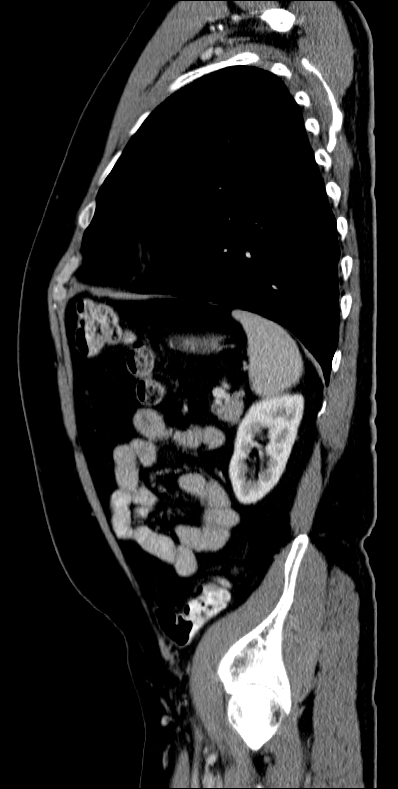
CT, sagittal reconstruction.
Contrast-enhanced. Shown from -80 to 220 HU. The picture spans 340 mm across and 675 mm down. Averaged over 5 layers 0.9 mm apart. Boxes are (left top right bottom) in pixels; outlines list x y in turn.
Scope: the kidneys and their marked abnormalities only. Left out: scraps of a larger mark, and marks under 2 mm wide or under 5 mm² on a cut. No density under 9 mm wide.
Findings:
Left kidney tissue: outline (288 393 299 393 303 397 305 408 292 449 286 460 286 464 278 481 260 500 256 502 255 505 243 505 237 499 233 491 233 485 229 474 229 468 236 445 237 430 241 425 248 410 253 404 266 401).